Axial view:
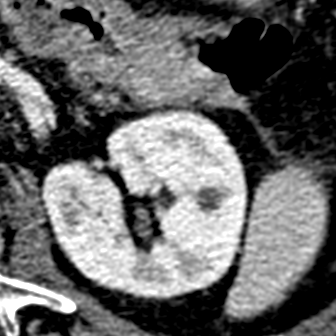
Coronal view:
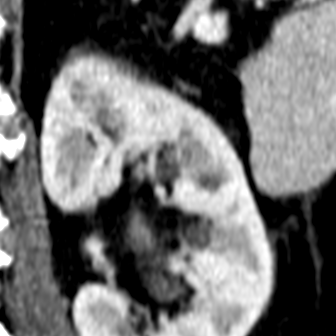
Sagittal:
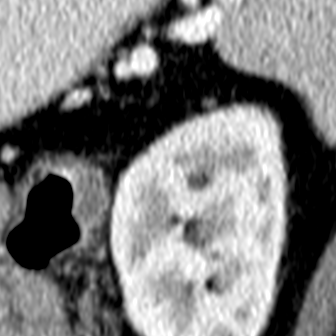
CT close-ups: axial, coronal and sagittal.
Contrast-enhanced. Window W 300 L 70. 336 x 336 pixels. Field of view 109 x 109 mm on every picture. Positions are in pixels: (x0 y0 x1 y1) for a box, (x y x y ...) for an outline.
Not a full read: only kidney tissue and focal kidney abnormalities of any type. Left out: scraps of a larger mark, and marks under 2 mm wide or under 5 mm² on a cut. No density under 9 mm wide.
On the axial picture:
Left kidney tissue: outline (158 115 199 115 212 120 212 122 224 132 224 135 231 144 232 150 239 155 241 171 246 174 246 186 249 190 249 205 246 209 246 221 241 225 239 248 236 252 236 258 232 260 231 266 224 275 224 278 216 281 211 288 194 291 192 293 184 293 182 295 174 295 170 300 154 300 153 297 149 295 134 295 112 288 103 288 100 283 91 281 87 275 68 258 63 246 56 241 51 224 51 216 46 202 43 199 43 180 48 176 54 166 82 161 93 168 101 178 106 178 114 184 121 200 121 215 126 234 131 237 137 246 143 249 147 249 152 246 158 240 161 233 161 228 158 224 158 211 166 210 170 206 173 197 162 185 156 187 150 186 148 190 134 190 127 185 121 170 112 165 112 159 109 155 109 140 115 129 126 124 132 124 134 120 137 119 156 117).
[{"finding": "lesion", "kidney": "left", "site": "lateral part", "size": "0.9 x 0.8 cm", "location": "(193 186 226 211)"}]
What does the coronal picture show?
Left kidney tissue: outline (81 57 100 58 128 74 141 78 147 83 165 87 172 93 195 105 217 124 236 152 242 167 246 170 251 194 254 203 258 207 261 222 273 253 273 288 271 296 263 314 248 335 80 335 74 319 75 299 78 291 90 284 111 285 122 292 131 306 134 327 140 334 145 334 156 324 159 318 175 316 184 309 189 308 196 296 196 283 192 269 193 248 201 243 205 236 205 227 199 219 194 215 184 214 174 204 172 179 176 171 163 153 158 158 152 168 143 172 131 161 123 162 119 171 119 180 117 182 104 183 99 189 100 195 91 206 81 210 65 211 54 203 43 180 43 116 48 106 55 78 62 72 67 63) (cut off by the picture's edge).
[{"finding": "lesion", "kidney": "left", "site": "lateral mid portion", "size": "0.9 x 0.7 cm", "location": "(193 171 226 194)"}]
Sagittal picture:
Left kidney tissue: outline (227 107 254 107 265 112 278 126 281 135 282 157 288 175 288 237 283 245 278 273 278 288 274 294 268 322 260 335 141 335 130 323 123 284 119 278 114 254 110 250 109 244 109 222 113 212 119 179 133 160 139 158 154 141 178 123 185 122 202 113 219 112) (partly outside the picture).
[{"finding": "lesion", "kidney": "left", "notes": "only its edge is cut here", "location": "(165 213 183 226)"},
{"finding": "lesion", "kidney": "left", "size": "0.9 x 0.7 cm", "location": "(186 167 210 194)"}]
Axial (193 186 226 211), coronal (193 171 226 194) and sagittal (186 167 210 194) show the same lesion: left kidney, lateral mid portion, 9 mm wide, 7 mm deep and 7 mm tall on these cuts.